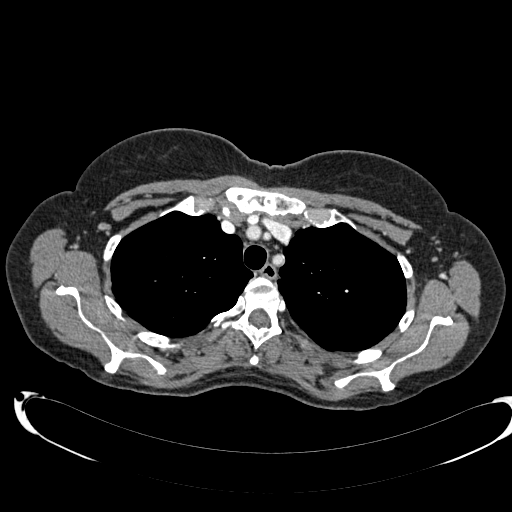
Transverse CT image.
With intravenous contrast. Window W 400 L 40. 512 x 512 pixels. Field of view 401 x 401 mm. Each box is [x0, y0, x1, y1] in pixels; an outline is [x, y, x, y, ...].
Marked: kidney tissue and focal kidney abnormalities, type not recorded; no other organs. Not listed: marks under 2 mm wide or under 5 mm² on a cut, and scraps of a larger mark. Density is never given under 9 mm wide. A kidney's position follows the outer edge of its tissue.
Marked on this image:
The slice lies above the level of the kidneys, by about 23 cm; no kidney tissue is cut.